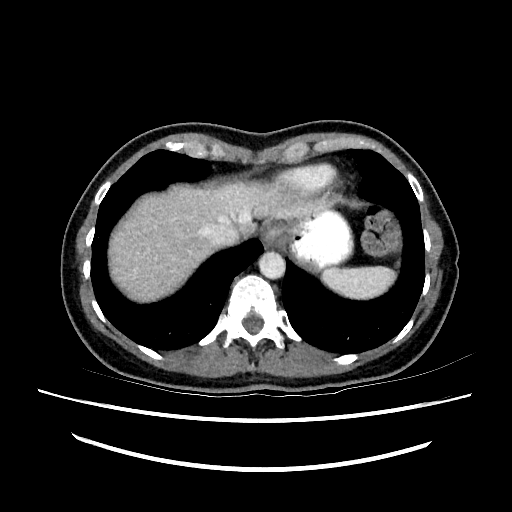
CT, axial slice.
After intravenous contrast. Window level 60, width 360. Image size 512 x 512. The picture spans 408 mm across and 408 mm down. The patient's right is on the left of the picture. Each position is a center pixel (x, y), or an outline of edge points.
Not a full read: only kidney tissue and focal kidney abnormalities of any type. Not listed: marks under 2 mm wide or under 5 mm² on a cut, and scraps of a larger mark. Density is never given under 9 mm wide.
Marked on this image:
The slice lies above the level of the kidneys, by less than 3 cm; no kidney tissue is cut.